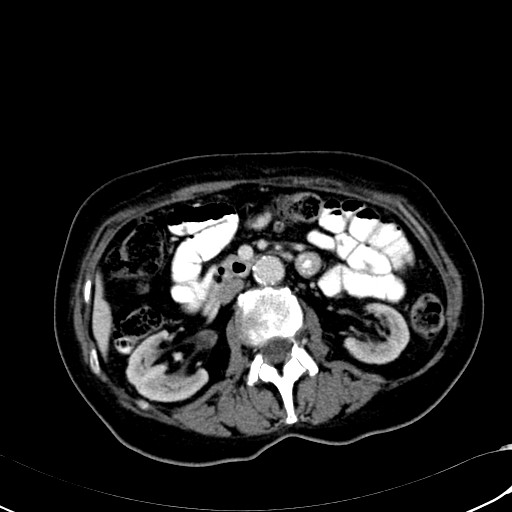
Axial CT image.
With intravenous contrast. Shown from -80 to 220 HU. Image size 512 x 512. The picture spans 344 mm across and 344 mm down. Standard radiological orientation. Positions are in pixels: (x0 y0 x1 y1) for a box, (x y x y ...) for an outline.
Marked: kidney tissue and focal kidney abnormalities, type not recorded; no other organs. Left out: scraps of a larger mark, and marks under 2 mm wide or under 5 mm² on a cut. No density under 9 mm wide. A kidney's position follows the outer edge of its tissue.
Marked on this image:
Right kidney (125 329 210 404), cut through its mid portion. Left kidney (343 300 411 365).